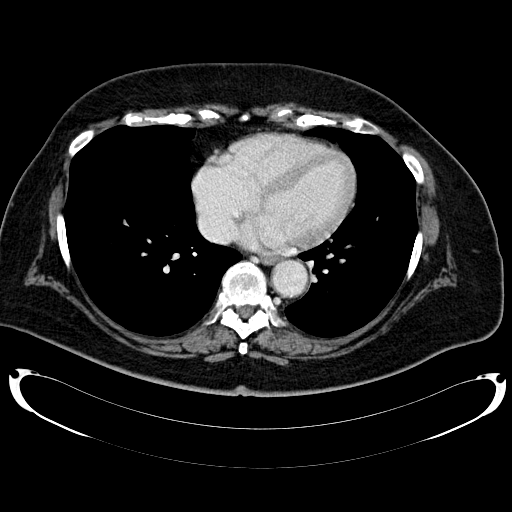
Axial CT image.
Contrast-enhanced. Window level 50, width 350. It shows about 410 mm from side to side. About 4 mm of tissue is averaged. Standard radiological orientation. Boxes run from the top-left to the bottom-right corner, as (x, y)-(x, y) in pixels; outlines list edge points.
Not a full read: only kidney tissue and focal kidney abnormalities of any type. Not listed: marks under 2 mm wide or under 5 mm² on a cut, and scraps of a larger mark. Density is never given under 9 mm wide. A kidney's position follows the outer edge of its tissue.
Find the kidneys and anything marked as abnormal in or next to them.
This slice is roughly 13 cm above the level of the kidney and shows no kidney.